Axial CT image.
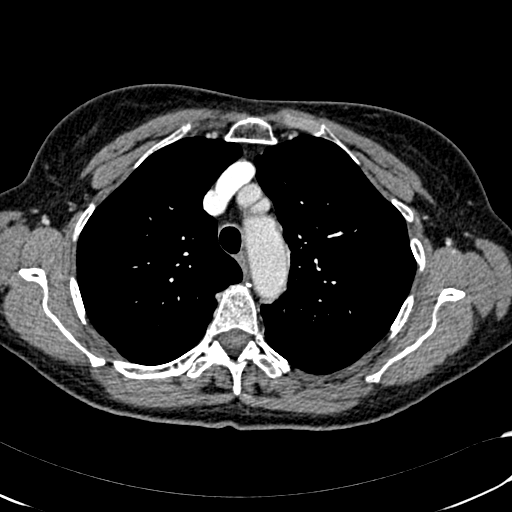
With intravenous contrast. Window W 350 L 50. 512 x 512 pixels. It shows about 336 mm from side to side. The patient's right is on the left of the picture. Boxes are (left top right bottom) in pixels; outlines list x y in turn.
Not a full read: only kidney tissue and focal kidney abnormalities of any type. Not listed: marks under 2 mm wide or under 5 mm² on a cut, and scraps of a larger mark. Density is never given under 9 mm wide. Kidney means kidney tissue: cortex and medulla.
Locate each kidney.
This slice is about 20 cm above the level of the kidneys and shows no kidney.
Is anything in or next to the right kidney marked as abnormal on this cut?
No.
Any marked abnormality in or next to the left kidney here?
No.